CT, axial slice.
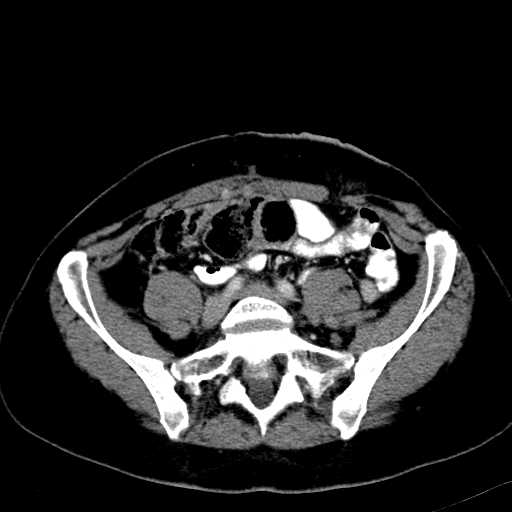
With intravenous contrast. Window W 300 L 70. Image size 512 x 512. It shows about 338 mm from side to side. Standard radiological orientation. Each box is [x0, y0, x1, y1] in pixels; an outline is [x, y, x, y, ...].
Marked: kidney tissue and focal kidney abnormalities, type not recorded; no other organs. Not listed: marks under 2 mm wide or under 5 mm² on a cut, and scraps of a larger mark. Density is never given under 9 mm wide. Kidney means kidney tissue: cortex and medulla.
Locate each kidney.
This slice is roughly 5 cm below the level of the kidneys and shows no kidney.
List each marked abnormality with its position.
None.